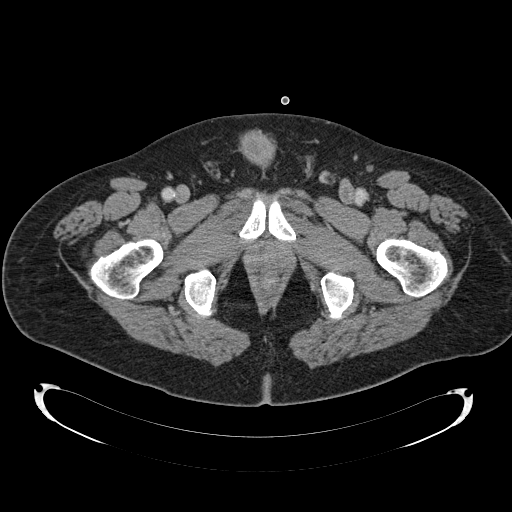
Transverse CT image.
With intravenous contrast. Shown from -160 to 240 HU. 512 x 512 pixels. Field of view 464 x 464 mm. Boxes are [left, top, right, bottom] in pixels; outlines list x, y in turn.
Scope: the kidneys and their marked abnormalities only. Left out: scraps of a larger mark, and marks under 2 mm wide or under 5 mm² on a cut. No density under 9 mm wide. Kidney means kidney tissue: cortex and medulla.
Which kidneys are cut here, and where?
No kidney is on this slice, which lies roughly 23 cm below the level of the kidneys.
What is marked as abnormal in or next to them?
None.